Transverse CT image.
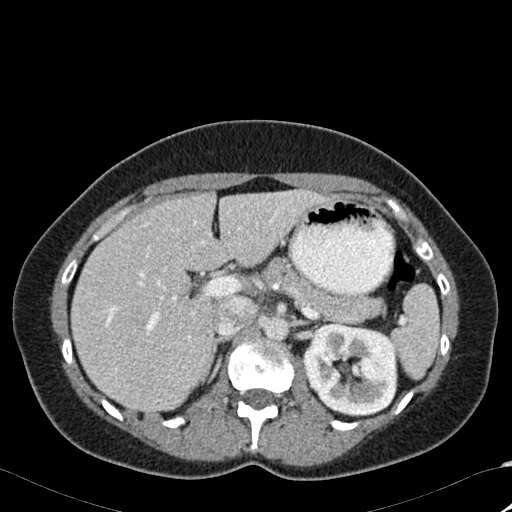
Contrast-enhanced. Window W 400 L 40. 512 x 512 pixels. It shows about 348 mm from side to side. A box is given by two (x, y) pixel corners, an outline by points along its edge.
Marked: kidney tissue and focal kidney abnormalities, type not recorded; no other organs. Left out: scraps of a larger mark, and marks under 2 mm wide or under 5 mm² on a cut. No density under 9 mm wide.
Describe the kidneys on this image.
The right kidney is not seen on this cut. Left kidney tissue: outline (330, 325) (342, 325) (346, 327) (356, 327) (378, 331) (384, 334) (391, 342) (396, 362) (396, 386) (394, 390) (394, 396) (391, 402) (382, 410) (372, 413) (371, 415) (345, 415) (339, 413) (322, 402) (318, 393) (310, 386) (306, 372) (305, 352) (307, 348) (312, 344) (315, 333) (319, 329).
No focal abnormality is recorded in the left kidney on this cut.